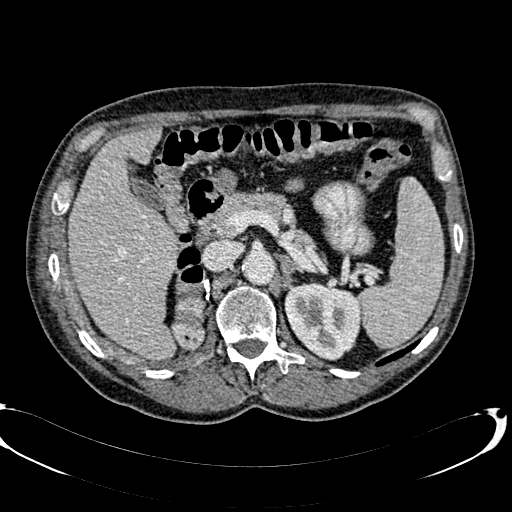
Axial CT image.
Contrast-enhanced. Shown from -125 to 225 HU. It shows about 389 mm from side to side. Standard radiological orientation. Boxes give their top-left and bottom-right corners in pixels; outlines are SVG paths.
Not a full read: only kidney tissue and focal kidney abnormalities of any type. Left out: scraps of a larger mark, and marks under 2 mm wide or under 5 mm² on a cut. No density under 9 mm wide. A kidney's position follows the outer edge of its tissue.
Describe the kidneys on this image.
The right renal fossa holds no kidney. The left renal parenchyma is at x1=283 y1=282 x2=361 y2=362, cut through its upper pole.
The left kidney shows no marked focal abnormality here.